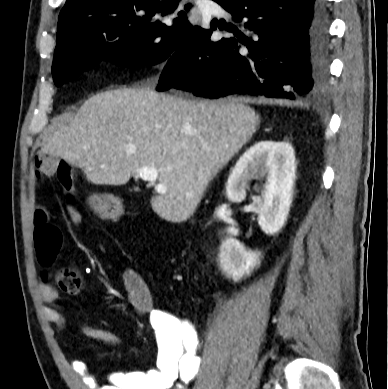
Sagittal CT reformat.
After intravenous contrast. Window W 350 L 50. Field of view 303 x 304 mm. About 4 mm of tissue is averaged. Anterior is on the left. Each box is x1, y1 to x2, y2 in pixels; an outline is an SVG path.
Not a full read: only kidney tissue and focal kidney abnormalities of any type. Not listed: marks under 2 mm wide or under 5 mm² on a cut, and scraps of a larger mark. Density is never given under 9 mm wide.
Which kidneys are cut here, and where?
Right kidney tissue: in two parts, outline M222 234L236 236L249 251L255 250L258 252V261L256 266L250 273L238 281L229 278L218 265V261L221 258L219 249L221 245L220 236Z and outline M267 139H272L275 141H287L293 149L296 163L293 196L289 212L283 227L274 235H268L262 230L258 223V214L256 212L260 204L258 198L261 194L262 187L266 181L265 176L259 177L251 181L248 185L246 196L240 201H231L226 194V183L231 171L240 157L253 145L262 140Z.
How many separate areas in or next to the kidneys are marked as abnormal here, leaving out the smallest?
One.
- Right renal lesion, at x1=231 y1=255 x2=240 y2=261; only its edge is cut here.